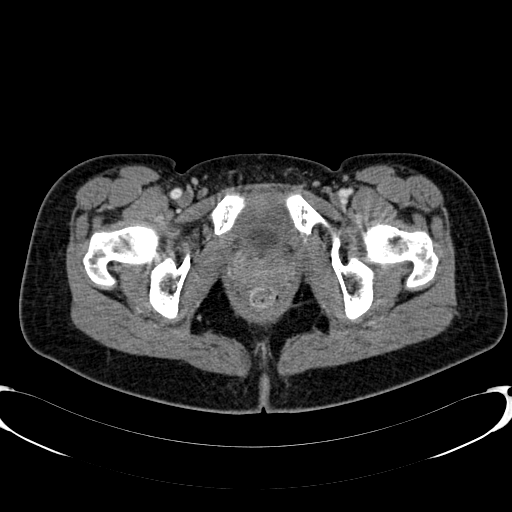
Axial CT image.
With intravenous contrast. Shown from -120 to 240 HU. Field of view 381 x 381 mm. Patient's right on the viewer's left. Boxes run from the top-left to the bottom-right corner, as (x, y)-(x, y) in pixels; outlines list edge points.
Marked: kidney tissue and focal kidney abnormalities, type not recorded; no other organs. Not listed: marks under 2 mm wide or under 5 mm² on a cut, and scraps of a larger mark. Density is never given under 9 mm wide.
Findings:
This slice is roughly 17 cm below the level of the kidneys and shows no kidney.